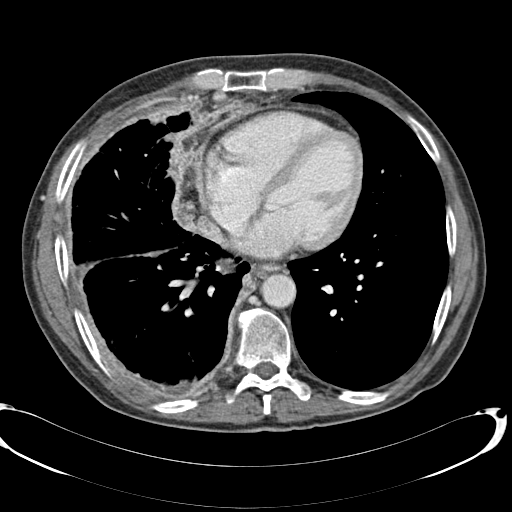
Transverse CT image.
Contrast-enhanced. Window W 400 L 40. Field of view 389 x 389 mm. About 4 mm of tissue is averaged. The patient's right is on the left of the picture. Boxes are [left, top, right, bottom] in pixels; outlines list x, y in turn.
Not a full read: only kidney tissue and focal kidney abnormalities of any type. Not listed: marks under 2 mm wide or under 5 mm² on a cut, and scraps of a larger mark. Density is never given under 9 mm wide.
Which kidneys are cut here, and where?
No kidney is on this slice, which lies roughly 9 cm above the level of the kidney.
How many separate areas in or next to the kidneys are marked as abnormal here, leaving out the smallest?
None.